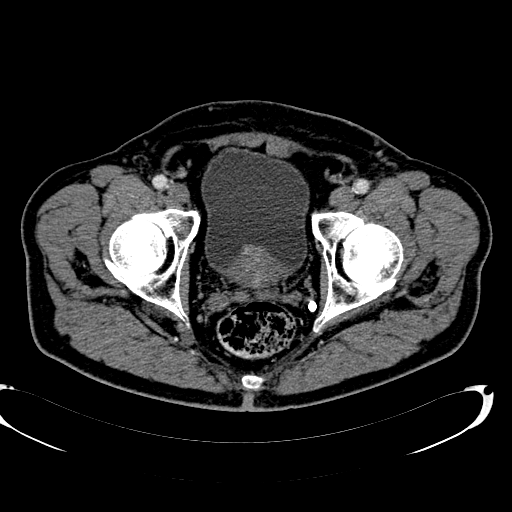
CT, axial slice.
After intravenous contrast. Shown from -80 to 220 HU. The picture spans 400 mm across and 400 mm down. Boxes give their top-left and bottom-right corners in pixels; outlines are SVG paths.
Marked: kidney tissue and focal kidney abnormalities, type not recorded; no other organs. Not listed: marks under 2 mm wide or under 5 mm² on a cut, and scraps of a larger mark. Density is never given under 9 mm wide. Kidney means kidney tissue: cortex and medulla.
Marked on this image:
This slice is about 16 cm below the level of the kidney and shows no kidney.